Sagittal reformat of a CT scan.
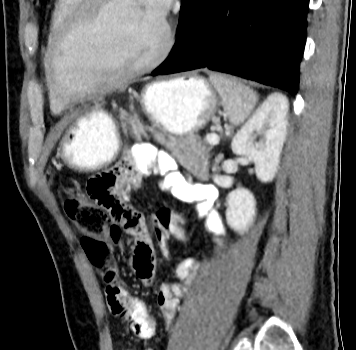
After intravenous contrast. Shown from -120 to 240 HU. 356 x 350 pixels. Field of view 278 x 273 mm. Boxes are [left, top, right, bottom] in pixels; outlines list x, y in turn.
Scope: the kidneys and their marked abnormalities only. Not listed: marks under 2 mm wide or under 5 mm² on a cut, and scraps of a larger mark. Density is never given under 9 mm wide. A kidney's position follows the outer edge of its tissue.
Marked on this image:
Left kidney tissue: in two parts, outline [238, 189, 246, 189, 251, 192, 253, 197, 253, 202, 255, 205, 255, 210, 249, 224, 242, 230, 231, 226, 228, 222, 227, 217, 227, 206, 229, 202, 229, 194, 233, 190] and outline [273, 92, 281, 92, 286, 98, 286, 114, 288, 118, 288, 125, 287, 133, 283, 139, 281, 146, 281, 156, 279, 162, 272, 177, 272, 180, 265, 183, 259, 179, 255, 161, 253, 158, 253, 153, 250, 152, 244, 155, 238, 155, 231, 149, 231, 143, 235, 135, 261, 107, 266, 98].
No focal abnormality is marked in the left kidney on this image.